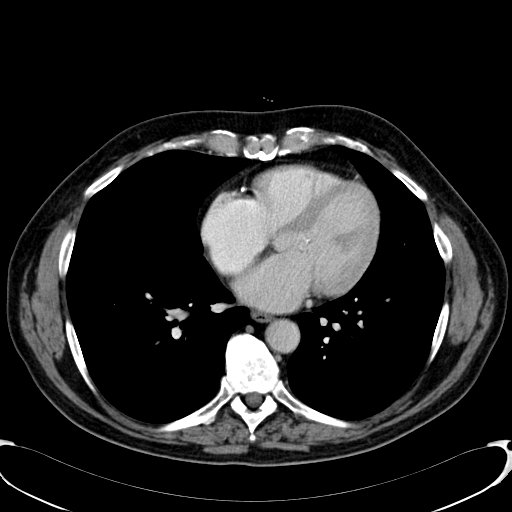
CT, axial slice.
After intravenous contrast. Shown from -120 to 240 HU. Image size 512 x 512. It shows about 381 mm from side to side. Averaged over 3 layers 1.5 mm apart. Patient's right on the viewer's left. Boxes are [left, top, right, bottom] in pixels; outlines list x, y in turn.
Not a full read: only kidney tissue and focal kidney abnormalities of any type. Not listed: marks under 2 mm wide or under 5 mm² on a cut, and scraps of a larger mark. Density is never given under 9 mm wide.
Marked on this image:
This slice is about 12 cm above the level of the kidneys and shows no kidney.